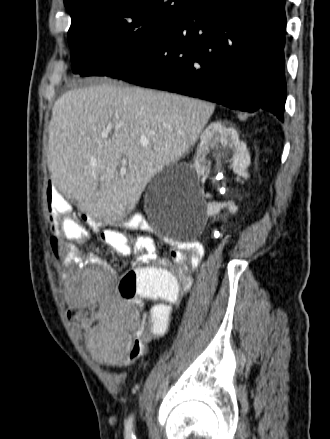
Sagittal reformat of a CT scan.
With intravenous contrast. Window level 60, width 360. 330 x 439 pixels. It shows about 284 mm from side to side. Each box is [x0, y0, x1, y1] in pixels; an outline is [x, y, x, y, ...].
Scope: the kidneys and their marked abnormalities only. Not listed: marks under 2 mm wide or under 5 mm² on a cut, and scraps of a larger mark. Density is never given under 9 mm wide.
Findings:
Right kidney tissue: in two parts, outline [216, 120, 226, 120, 228, 122, 233, 122, 237, 126, 239, 136, 250, 153, 248, 178, 244, 179, 240, 176, 236, 176, 231, 166, 234, 157, 234, 153, 223, 145, 214, 146, 208, 150, 206, 156, 208, 167, 206, 174, 201, 179, 198, 178, 196, 172, 190, 168, 194, 162, 194, 158, 198, 150, 200, 137, 209, 123, 214, 122] and outline [206, 202, 223, 202, 226, 205, 232, 205, 236, 210, 235, 211, 227, 211, 225, 213, 221, 213, 215, 218, 207, 219].
| Finding | Site and notes | Size | Density | Location |
|---|---|---|---|---|
| focal abnormality, right kidney | - | 72 x 57 mm | average density 15 HU, near water density | outline [190, 160, 193, 160, 194, 163, 190, 166, 197, 172, 200, 190, 206, 198, 204, 200, 206, 202, 207, 219, 203, 227, 199, 242, 173, 242, 172, 239, 165, 239, 152, 230, 143, 210, 143, 197, 148, 183, 150, 182, 151, 178, 156, 175, 158, 171, 164, 169, 167, 165, 177, 164, 179, 162, 188, 162] |
| focal abnormality, right kidney | smaller than 5 mm in this plane | - | - | [245, 144, 250, 149] |